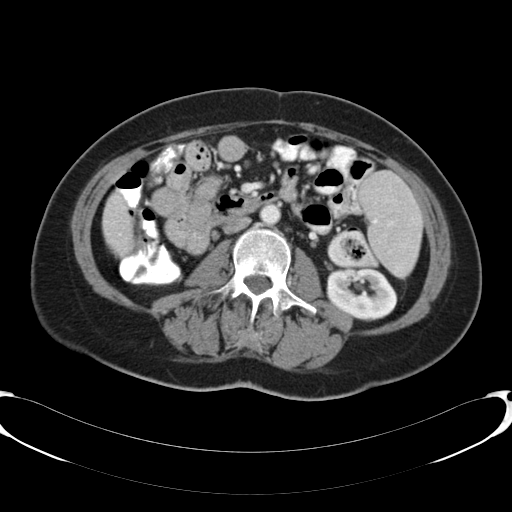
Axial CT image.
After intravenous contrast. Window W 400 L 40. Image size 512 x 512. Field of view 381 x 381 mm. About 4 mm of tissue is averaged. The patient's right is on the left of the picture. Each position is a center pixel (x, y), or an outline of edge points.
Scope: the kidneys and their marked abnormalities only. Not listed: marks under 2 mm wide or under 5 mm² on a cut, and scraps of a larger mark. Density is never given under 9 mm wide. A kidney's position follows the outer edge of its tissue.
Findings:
The right kidney is not seen on this cut. Left kidney tissue: outline (352, 269) (356, 271) (362, 269) (372, 269) (379, 271) (388, 280) (390, 285) (397, 294) (397, 303) (393, 311) (382, 318) (374, 320) (362, 320) (348, 314) (333, 304) (327, 294) (328, 277) (331, 274) (338, 271) (346, 271).
No focal lesion is recorded in the left kidney on this cut.